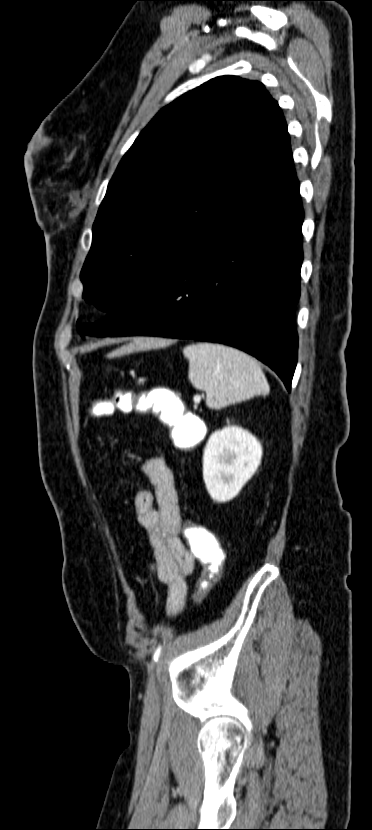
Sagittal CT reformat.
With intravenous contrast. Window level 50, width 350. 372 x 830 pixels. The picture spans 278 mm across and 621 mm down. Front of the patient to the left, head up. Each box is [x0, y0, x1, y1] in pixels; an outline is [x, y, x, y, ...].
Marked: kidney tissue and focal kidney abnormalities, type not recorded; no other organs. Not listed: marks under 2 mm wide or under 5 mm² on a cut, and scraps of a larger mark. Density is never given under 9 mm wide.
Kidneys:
Left kidney [200, 423, 265, 503].
The left kidney shows no marked abnormality here.